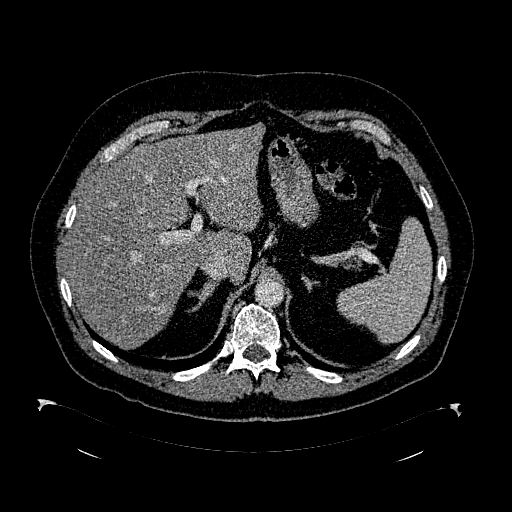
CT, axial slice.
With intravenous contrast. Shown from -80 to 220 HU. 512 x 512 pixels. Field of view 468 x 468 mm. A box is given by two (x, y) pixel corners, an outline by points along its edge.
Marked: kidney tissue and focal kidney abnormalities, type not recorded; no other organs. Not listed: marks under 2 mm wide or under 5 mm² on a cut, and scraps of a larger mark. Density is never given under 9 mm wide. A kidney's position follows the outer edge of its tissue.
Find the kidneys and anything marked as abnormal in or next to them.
The slice lies above the level of the kidneys, by less than 3 cm; no kidney tissue is cut.